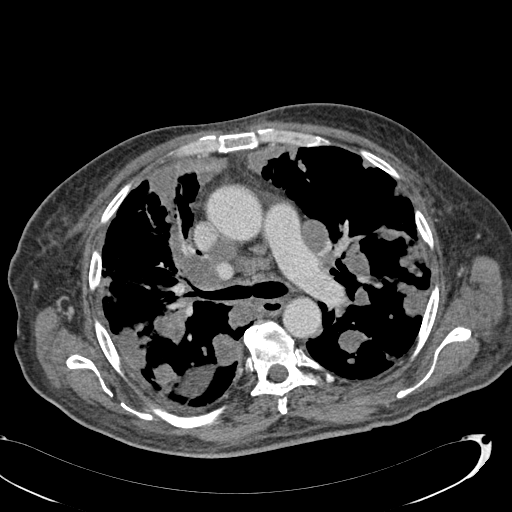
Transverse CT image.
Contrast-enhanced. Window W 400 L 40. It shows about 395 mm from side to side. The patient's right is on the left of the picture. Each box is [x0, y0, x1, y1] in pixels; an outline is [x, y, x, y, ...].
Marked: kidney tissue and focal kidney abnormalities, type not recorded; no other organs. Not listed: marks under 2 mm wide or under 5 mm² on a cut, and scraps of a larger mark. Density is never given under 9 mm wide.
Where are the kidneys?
This slice is roughly 15 cm above the level of the kidneys and shows no kidney.
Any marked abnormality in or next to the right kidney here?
No.
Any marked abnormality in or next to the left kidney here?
No.